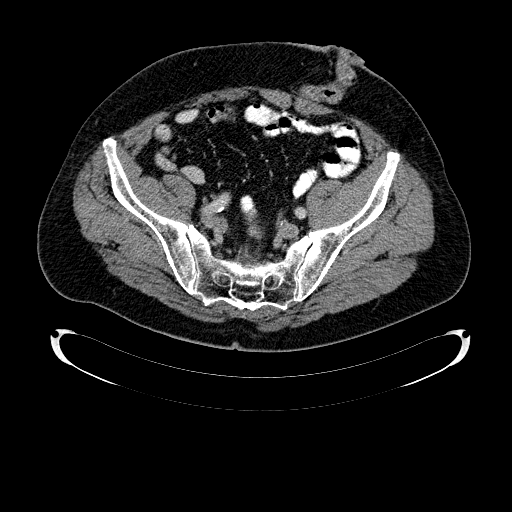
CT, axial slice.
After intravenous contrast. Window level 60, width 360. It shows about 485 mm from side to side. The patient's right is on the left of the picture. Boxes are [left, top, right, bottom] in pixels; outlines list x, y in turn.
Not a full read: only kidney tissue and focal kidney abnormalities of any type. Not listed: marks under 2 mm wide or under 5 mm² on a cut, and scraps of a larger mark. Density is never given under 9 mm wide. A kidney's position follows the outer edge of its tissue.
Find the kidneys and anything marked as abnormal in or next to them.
No kidney is on this slice, which lies roughly 9 cm below the level of the kidneys.